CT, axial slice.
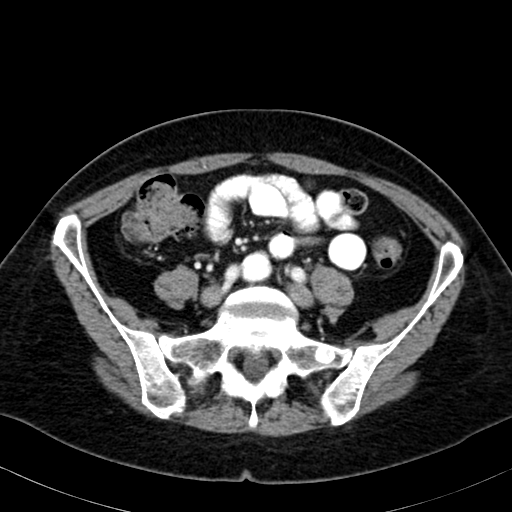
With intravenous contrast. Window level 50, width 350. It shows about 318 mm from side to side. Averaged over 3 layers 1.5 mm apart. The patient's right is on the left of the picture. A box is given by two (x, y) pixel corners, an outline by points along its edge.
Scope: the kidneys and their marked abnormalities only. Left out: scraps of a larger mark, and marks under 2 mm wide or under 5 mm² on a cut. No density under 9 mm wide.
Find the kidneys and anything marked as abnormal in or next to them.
The slice lies below the level of the kidneys, by roughly 8 cm; no kidney tissue is cut.